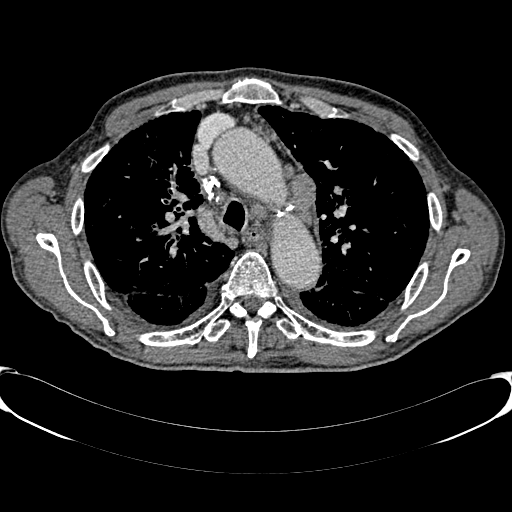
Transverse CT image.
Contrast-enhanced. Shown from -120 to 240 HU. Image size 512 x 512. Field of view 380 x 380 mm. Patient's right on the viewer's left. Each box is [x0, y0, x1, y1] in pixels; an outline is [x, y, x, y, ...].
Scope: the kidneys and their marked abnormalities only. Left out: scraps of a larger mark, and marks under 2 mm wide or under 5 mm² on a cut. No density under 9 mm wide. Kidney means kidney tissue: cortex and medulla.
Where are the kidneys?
No kidney is on this slice, which lies roughly 18 cm above the level of the kidneys.
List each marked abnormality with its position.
None.